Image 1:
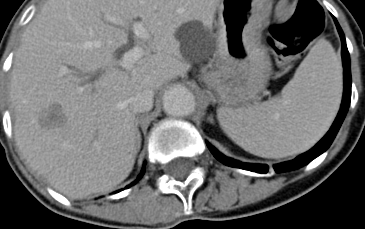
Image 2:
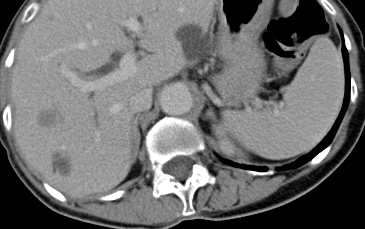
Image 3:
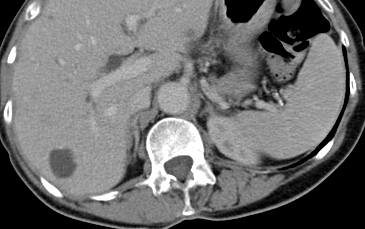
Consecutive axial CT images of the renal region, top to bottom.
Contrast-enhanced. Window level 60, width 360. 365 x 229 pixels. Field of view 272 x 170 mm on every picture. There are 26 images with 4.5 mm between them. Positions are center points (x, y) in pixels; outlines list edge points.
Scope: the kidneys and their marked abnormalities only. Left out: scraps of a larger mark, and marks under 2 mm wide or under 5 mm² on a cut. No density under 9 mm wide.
The left kidney comes into view on image 2. On image 2, left kidney center (230, 142). No lesion is marked on images 1 to 3.
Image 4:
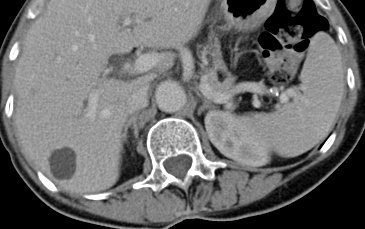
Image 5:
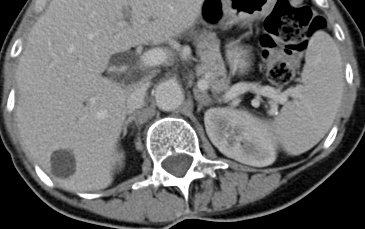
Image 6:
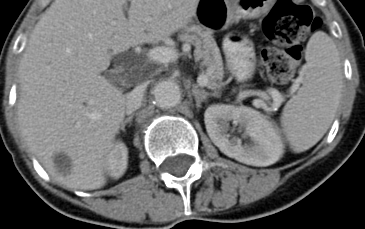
The right kidney comes into view on image 5. On image 5, right kidney center (119, 161) and left kidney center (241, 137). No lesion is marked on images 4 to 6.
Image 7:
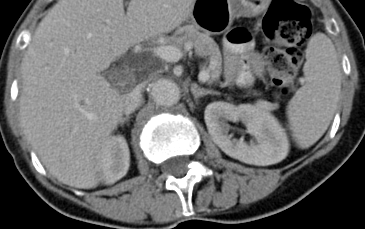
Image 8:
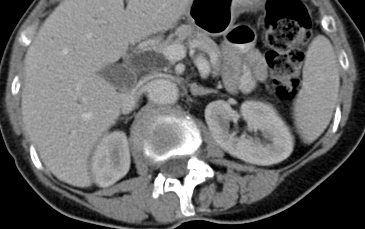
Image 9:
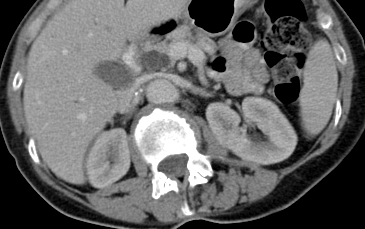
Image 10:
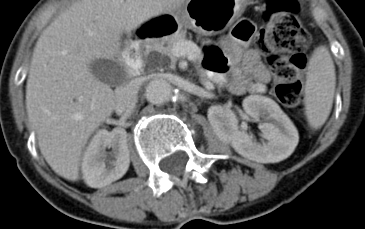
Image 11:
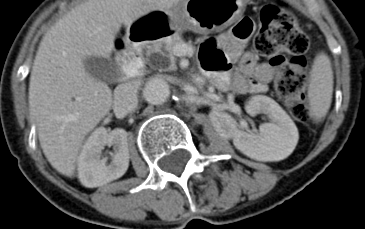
Image 8: right kidney center (111, 159) and left kidney center (249, 132). Images 7 to 11: no lesion recorded.
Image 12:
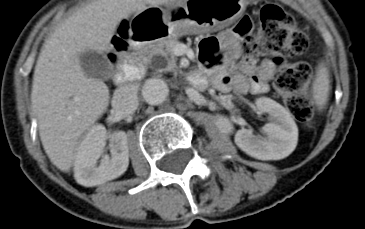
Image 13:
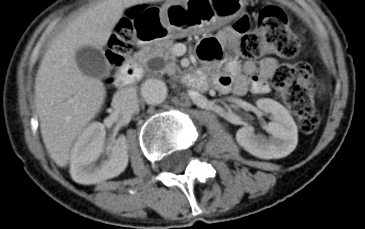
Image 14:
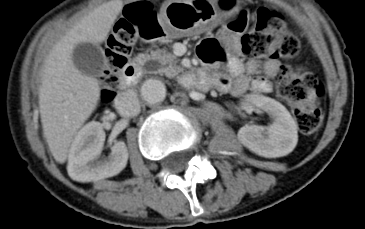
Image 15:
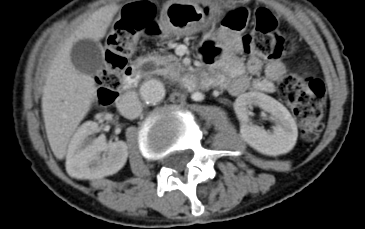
On image 15, right kidney center (97, 151) and left kidney center (266, 124). No lesion is marked on images 12 to 15.
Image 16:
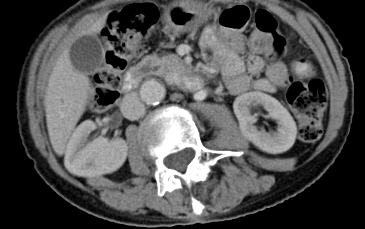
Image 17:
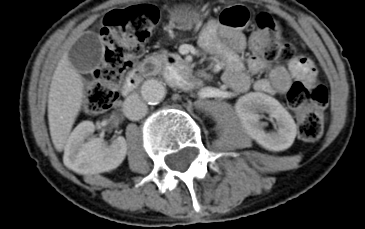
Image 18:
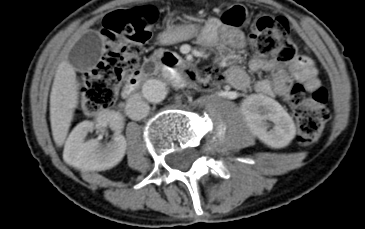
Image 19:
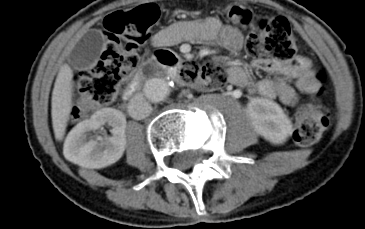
Image 18: right kidney center (95, 141) and left kidney center (267, 121).
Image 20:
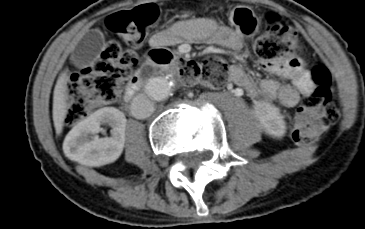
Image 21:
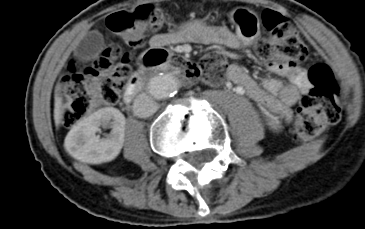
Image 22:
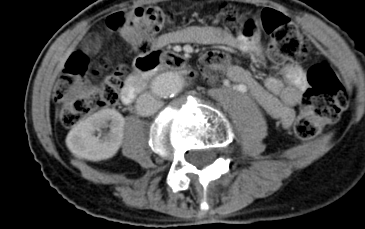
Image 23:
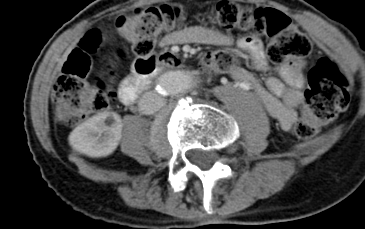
Image 22: right kidney center (95, 135). The right kidney has a lesion of 5 x 4 mm, lateral lower pole, on images 20 to 21, widest on image 20 at center (72, 149). A further lesion on the right goes on past image 23. The left kidney ends on image 21.
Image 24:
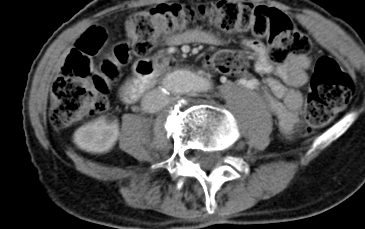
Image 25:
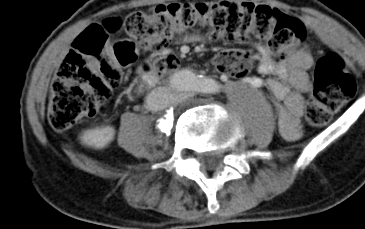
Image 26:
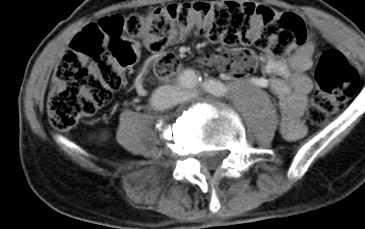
8 x 7 mm lesion of the right kidney, anteromedial lower pole, seen from image 22 to 24; on image 23 it is at center (109, 121). Right kidney: last seen on image 25.
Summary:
Right kidney: about 10 cm long, about 100 mL of kidney tissue, two marked lesions.
Left kidney: about 10 cm long, about 120 mL of kidney tissue, no marked lesions.